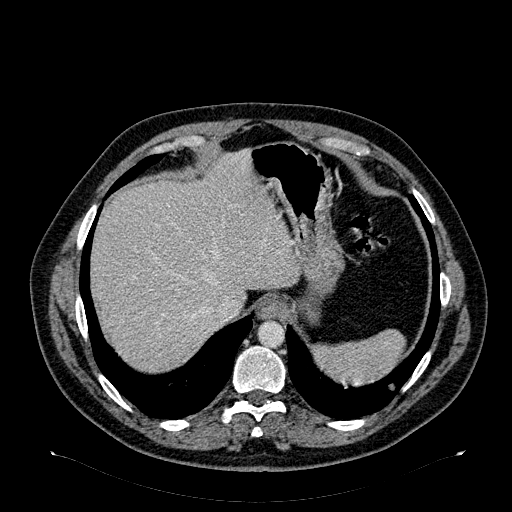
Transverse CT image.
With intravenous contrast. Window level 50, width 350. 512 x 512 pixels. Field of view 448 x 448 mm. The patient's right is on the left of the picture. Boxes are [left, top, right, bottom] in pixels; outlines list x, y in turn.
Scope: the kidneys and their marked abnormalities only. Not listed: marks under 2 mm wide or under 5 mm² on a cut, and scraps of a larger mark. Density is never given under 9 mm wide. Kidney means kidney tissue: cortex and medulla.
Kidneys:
The slice lies above the level of the kidneys, by roughly 5 cm; no kidney tissue is cut.